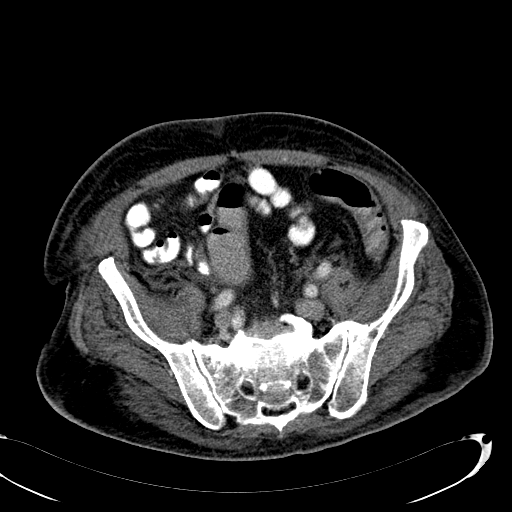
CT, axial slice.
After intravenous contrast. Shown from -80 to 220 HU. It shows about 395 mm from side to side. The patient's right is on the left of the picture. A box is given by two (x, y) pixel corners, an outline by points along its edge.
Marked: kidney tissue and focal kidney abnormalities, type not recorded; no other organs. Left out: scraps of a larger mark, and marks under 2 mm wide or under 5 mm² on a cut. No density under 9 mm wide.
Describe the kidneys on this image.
This slice is about 4 cm below the level of the kidneys and shows no kidney.